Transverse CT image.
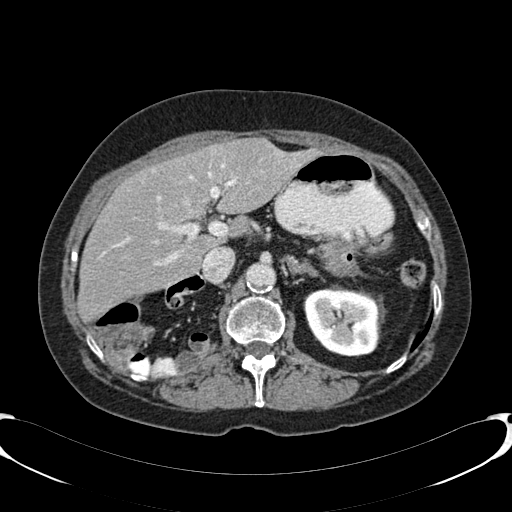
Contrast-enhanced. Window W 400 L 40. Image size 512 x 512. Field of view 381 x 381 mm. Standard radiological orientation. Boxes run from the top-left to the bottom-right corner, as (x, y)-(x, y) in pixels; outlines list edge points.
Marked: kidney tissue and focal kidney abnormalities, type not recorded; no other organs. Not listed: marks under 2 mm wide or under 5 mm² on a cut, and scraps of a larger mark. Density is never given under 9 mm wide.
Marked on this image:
The right kidney is not seen on this cut. Left kidney tissue: (303, 288)-(381, 358), at the level of its upper third.
No focal lesion is recorded in the left kidney on this cut.